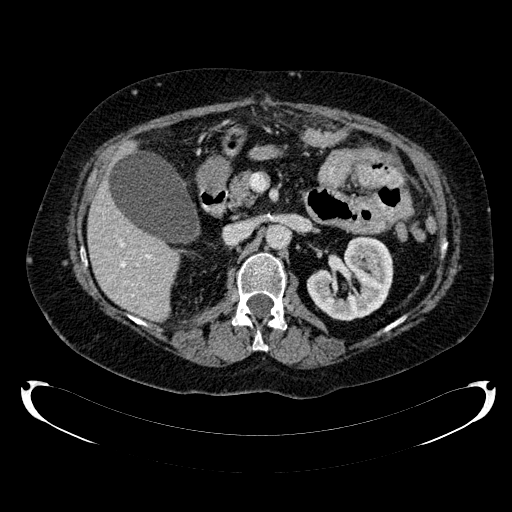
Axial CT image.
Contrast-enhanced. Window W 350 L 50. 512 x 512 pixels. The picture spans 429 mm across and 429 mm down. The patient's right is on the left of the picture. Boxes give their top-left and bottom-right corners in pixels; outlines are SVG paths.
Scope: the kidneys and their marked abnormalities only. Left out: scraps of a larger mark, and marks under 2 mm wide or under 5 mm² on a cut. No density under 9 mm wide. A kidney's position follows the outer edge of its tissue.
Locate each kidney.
The right kidney is absent. Left kidney x1=305 y1=236 x2=395 y2=322, at the level of its interpolar region.
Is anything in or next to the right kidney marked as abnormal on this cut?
No.
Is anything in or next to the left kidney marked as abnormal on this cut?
None to list on this cut.